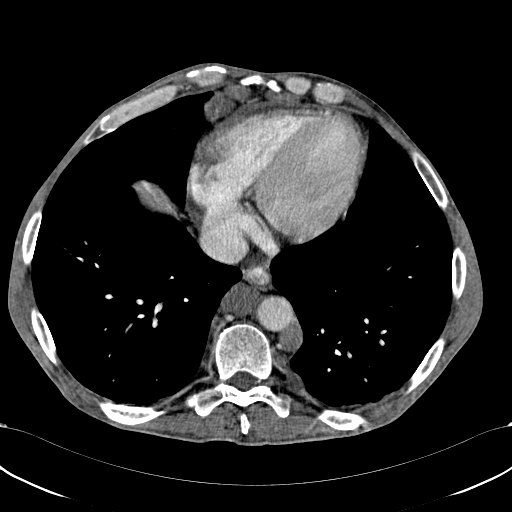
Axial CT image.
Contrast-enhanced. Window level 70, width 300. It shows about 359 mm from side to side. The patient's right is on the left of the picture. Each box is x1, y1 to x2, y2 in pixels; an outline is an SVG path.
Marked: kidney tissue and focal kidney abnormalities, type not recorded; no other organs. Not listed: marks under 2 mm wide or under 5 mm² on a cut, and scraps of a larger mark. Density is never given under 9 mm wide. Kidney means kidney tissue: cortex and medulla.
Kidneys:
This slice is roughly 11 cm above the level of the kidney and shows no kidney.